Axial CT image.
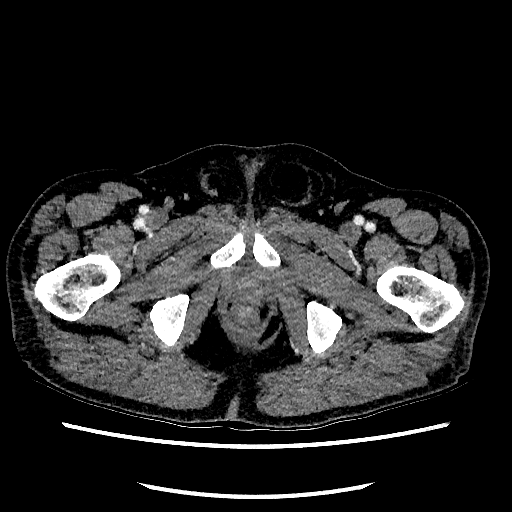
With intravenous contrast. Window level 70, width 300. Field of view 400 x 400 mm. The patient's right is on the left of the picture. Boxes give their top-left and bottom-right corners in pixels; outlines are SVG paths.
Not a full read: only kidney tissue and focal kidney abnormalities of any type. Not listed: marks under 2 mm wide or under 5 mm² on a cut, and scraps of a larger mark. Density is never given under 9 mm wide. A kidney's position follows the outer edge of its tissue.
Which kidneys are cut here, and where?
This slice is roughly 22 cm below the level of the kidneys and shows no kidney.
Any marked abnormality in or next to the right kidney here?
No.
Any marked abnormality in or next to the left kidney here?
No.